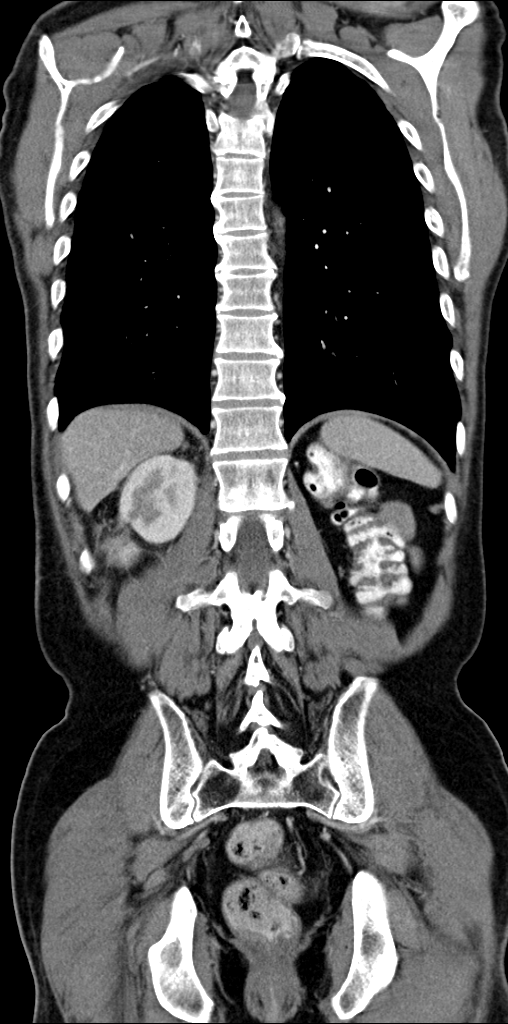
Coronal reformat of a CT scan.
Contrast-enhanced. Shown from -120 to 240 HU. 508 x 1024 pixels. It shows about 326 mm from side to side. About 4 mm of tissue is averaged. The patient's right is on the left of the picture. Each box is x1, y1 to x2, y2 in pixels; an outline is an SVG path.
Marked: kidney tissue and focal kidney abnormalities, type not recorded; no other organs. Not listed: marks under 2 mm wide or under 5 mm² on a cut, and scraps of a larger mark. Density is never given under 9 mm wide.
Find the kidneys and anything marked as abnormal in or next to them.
Right kidney tissue: in two parts, outline M114 538H122L130 541L137 548L138 555L136 560L127 564L116 563L113 560L112 556L110 554V542Z and outline M160 454H170L173 457L188 463L194 469L197 474L195 481L196 501L189 516L179 532L165 543H152L138 535L132 529L125 527L121 523L120 499L122 491L132 473L141 463Z. The left kidney is not seen on this cut.